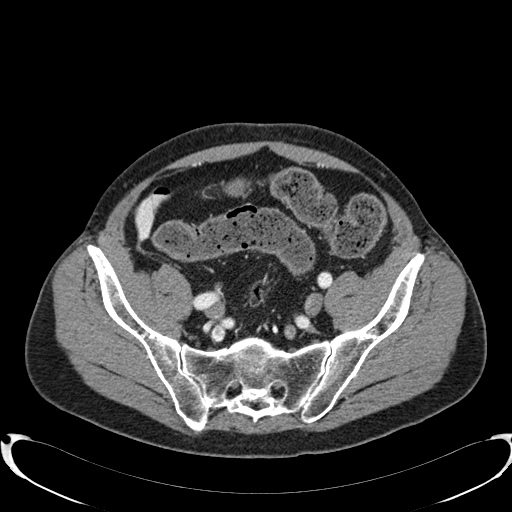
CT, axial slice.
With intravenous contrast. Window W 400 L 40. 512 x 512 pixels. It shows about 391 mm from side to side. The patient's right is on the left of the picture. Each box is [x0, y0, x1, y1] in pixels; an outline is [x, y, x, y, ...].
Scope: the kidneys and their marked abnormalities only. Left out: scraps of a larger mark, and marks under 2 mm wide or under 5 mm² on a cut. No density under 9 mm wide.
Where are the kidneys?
The slice lies below the level of the kidney, by roughly 9 cm; no kidney tissue is cut.
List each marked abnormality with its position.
None.